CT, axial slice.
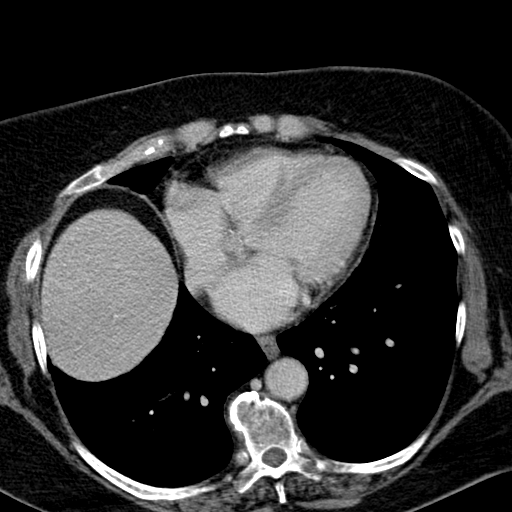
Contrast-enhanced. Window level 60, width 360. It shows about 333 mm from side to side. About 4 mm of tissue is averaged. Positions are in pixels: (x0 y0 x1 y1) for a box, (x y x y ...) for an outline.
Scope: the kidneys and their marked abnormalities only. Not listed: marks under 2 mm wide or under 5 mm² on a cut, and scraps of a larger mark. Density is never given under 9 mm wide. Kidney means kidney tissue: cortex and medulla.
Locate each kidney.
No kidney is on this slice, which lies roughly 9 cm above the level of the kidneys.
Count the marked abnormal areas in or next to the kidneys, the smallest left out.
None.